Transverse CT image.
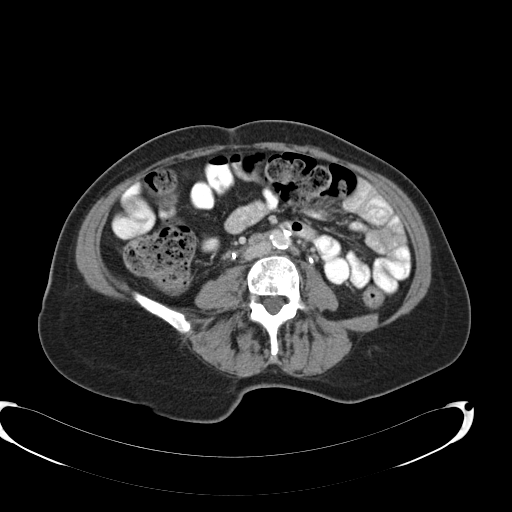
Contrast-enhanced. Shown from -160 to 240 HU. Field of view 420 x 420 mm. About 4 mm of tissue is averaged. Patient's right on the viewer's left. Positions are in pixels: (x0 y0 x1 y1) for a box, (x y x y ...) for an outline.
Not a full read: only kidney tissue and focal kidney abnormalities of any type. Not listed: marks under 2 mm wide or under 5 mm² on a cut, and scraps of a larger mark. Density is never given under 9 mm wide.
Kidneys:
The slice lies below the level of the kidneys, by less than 3 cm; no kidney tissue is cut.